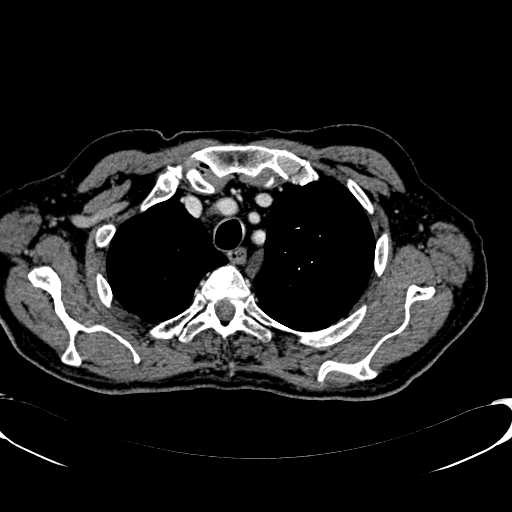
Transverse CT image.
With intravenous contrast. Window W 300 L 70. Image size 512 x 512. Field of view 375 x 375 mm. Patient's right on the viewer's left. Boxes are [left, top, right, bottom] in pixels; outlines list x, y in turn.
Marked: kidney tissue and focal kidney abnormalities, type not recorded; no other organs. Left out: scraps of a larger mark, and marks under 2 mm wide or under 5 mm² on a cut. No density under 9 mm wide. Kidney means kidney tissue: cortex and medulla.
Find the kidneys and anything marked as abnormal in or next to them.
This slice is roughly 23 cm above the level of the kidneys and shows no kidney.